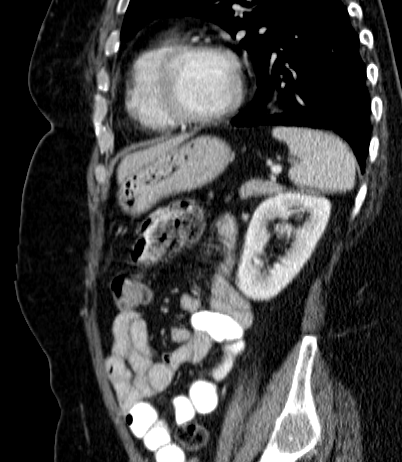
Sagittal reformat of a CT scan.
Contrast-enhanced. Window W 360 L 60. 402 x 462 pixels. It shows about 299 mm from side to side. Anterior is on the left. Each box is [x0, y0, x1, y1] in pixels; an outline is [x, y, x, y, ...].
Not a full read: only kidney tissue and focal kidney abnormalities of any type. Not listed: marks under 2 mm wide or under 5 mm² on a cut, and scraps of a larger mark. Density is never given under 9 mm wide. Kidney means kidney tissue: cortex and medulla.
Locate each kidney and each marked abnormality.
Left kidney tissue: outline [284, 193, 306, 193, 326, 198, 330, 202, 331, 213, 329, 215, 324, 233, 317, 243, 311, 256, 309, 257, 297, 275, 276, 296, 270, 300, 253, 300, 245, 296, 238, 288, 238, 269, 245, 246, 247, 230, 249, 228, 254, 213, 262, 202, 268, 198, 272, 198].
No focal abnormality is marked in the left kidney on this image.